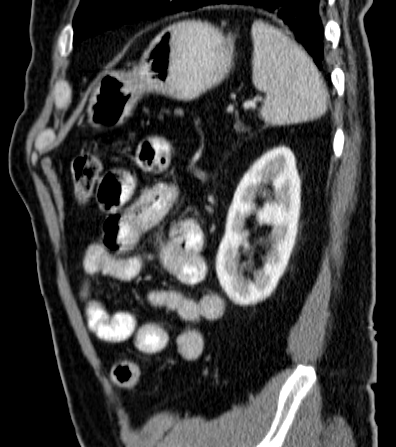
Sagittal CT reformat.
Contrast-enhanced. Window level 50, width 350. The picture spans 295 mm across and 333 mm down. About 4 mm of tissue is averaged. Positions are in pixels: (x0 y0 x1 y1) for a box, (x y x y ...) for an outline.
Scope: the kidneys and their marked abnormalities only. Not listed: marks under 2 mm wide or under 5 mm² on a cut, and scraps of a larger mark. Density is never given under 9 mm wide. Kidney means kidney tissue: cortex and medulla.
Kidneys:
The left renal parenchyma is at (213 144 303 308).
[{"finding": "focal lesion", "kidney": "left", "site": "posterior upper pole", "size": "5 mm", "location": "(285 175 292 184)"}]